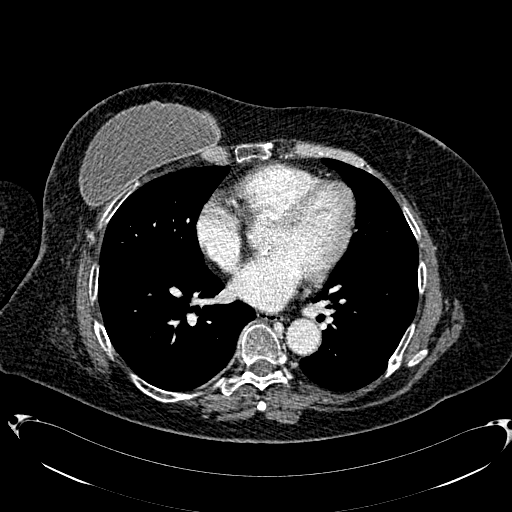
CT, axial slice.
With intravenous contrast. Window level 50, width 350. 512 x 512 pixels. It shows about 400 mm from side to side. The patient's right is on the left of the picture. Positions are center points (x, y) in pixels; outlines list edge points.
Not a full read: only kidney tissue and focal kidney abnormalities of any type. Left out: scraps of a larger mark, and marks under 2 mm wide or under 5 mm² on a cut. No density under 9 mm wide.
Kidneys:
This slice is about 11 cm above the level of the kidneys and shows no kidney.